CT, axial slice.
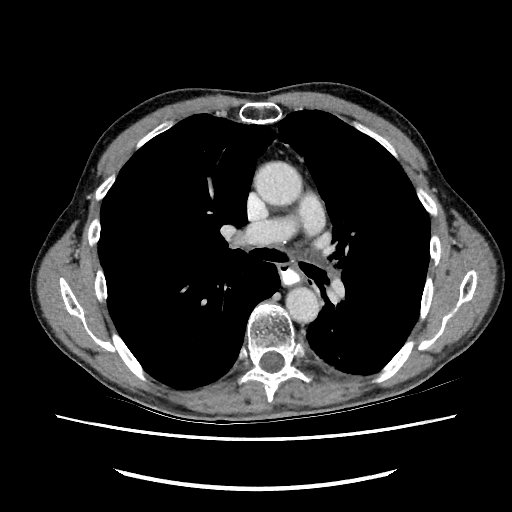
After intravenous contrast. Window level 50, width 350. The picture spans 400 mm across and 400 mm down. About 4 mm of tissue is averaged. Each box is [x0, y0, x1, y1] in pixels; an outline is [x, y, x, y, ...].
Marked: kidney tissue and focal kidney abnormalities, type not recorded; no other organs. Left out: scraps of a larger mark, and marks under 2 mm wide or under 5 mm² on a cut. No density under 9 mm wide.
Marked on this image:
This slice is roughly 15 cm above the level of the kidneys and shows no kidney.